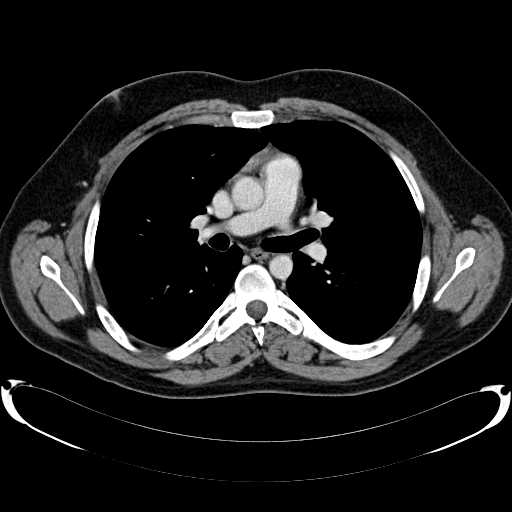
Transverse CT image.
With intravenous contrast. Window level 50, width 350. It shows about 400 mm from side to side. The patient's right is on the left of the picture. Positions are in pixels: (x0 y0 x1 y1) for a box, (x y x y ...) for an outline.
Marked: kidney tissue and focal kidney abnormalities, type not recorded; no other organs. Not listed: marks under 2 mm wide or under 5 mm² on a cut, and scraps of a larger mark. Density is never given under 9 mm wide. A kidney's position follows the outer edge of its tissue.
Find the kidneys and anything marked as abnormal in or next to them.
This slice is roughly 17 cm above the level of the kidneys and shows no kidney.